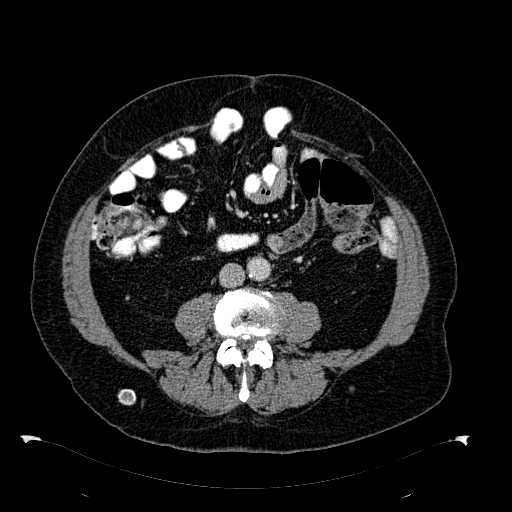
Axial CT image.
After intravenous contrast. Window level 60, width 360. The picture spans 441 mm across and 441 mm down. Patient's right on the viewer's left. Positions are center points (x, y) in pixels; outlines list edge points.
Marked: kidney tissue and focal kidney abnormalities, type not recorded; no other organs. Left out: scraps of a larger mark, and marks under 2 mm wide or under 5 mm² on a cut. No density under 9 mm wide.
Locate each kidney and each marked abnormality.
This slice is less than 3 cm below the level of the kidneys and shows no kidney.